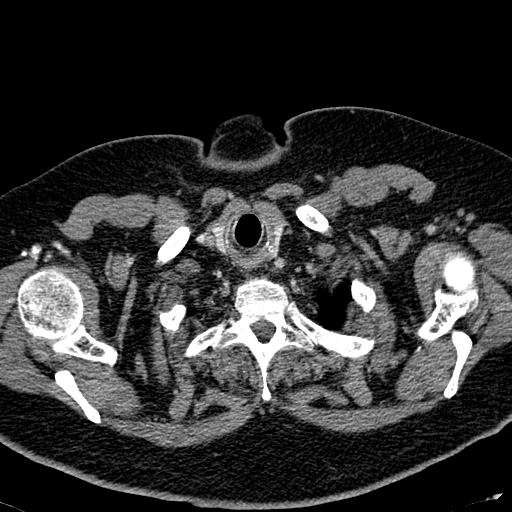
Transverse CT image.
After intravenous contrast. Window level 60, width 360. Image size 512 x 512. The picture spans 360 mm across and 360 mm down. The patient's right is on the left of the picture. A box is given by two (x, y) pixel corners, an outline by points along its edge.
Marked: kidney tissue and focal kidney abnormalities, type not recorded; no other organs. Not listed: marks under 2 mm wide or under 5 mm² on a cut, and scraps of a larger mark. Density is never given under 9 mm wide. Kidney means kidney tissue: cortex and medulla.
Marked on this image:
The slice lies above the level of the kidneys, by about 27 cm; no kidney tissue is cut.